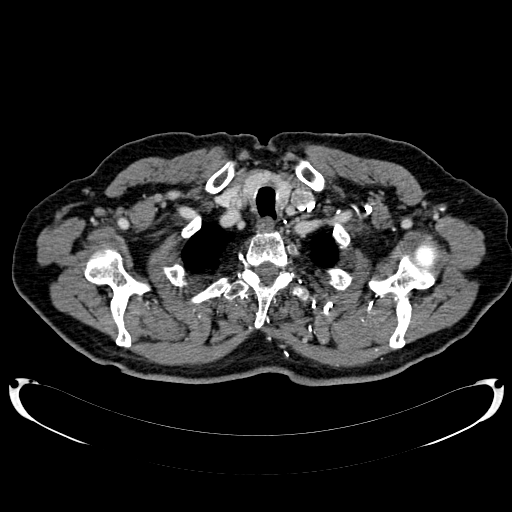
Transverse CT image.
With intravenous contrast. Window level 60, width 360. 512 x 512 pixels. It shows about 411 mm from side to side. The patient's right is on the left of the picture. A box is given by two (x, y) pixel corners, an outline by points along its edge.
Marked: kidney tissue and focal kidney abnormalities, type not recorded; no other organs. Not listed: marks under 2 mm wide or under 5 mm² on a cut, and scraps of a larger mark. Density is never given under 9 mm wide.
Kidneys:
This slice is roughly 26 cm above the level of the kidneys and shows no kidney.